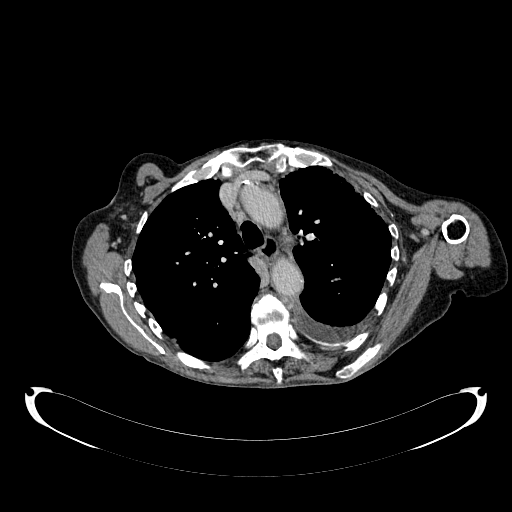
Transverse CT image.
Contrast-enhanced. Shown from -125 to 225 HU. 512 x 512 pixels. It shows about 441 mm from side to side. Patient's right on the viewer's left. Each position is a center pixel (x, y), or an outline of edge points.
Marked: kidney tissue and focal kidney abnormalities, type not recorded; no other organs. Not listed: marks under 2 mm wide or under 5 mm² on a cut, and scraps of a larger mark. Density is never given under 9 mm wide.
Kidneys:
This slice is roughly 15 cm above the level of the kidneys and shows no kidney.